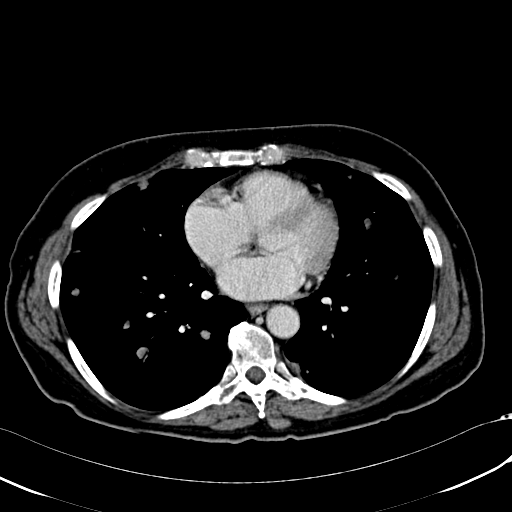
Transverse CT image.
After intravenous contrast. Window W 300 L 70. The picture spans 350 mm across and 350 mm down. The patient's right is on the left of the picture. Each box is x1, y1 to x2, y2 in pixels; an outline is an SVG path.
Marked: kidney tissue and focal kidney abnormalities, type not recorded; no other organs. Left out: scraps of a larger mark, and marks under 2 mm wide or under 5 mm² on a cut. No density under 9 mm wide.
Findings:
The slice lies above the level of the kidneys, by roughly 10 cm; no kidney tissue is cut.